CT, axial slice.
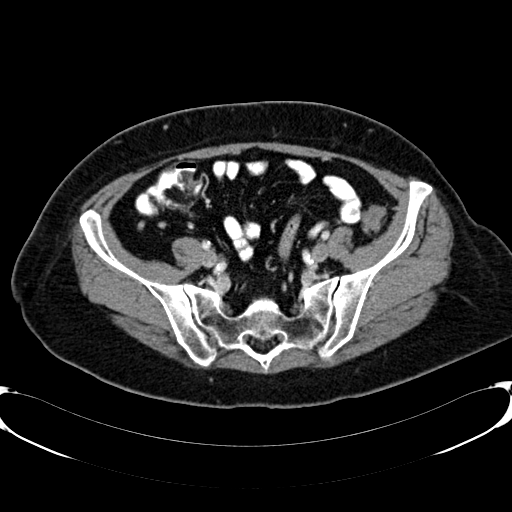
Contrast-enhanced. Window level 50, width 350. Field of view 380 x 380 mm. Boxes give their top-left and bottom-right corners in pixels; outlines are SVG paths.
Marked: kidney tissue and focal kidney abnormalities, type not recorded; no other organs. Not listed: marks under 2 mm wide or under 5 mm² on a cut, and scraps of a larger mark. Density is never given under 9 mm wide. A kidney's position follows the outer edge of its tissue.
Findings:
The slice lies below the level of the kidney, by about 6 cm; no kidney tissue is cut.